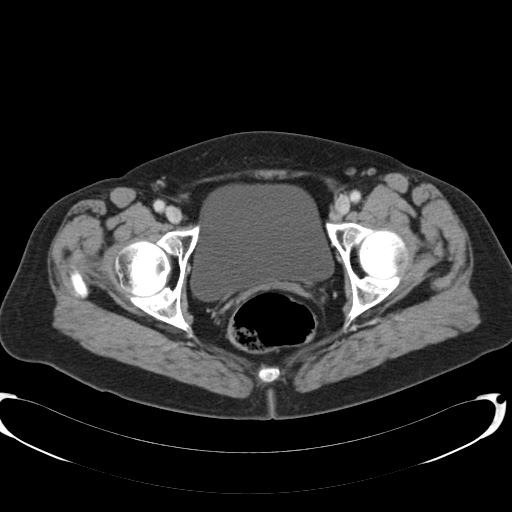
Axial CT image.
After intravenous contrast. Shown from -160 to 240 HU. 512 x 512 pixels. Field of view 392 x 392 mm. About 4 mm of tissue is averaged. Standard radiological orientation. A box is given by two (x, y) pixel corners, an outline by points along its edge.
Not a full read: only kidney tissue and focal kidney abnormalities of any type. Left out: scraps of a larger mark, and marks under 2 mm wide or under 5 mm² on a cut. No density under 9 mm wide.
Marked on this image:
The slice lies below the level of the kidneys, by roughly 16 cm; no kidney tissue is cut.